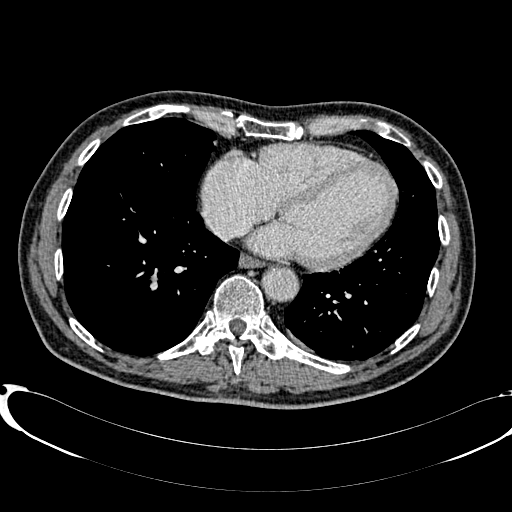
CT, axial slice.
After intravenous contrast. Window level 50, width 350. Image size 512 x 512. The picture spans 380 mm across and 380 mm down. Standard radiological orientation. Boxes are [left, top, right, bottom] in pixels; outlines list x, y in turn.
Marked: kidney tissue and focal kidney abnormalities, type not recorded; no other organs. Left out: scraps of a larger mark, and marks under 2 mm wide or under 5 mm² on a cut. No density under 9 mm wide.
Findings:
No kidney is on this slice, which lies about 12 cm above the level of the kidney.